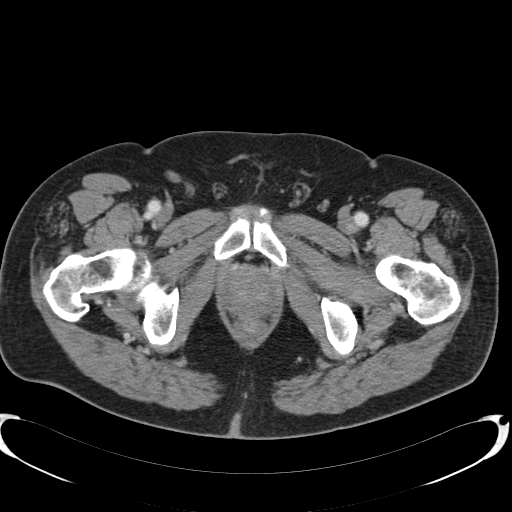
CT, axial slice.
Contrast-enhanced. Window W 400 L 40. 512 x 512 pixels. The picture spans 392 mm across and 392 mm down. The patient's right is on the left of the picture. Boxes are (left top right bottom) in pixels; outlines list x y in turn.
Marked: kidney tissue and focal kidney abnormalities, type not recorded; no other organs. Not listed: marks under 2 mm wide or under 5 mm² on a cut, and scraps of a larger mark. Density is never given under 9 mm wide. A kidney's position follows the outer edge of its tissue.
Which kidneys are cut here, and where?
This slice is about 17 cm below the level of the kidneys and shows no kidney.
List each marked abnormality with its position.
None.